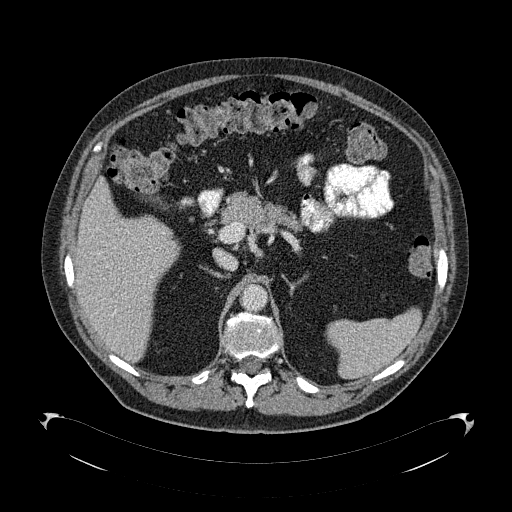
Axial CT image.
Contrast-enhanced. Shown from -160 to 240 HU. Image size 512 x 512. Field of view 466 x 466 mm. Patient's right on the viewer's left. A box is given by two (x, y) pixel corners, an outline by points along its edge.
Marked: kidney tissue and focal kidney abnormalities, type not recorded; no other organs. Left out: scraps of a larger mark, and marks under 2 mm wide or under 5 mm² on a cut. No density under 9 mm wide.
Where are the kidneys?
This slice is less than 3 cm above the level of the kidneys and shows no kidney.
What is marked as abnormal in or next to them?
None.